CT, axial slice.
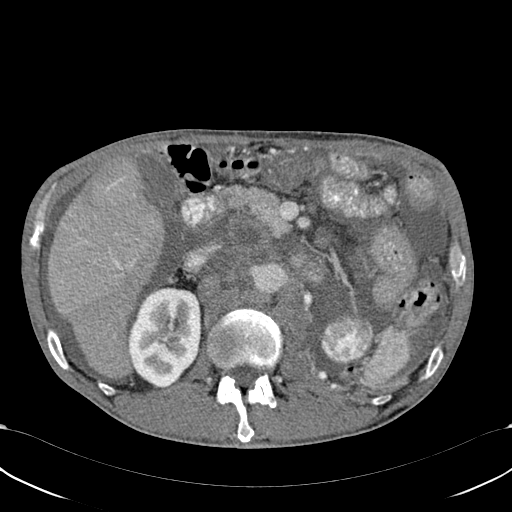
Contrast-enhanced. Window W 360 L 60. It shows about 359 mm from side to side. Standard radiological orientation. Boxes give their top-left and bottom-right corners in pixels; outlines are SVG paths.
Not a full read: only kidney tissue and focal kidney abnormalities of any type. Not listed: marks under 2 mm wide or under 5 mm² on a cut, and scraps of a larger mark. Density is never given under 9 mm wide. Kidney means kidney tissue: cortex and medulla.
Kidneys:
Right kidney x1=126 y1=288 x2=203 y2=389. The left kidney is absent.
No focal abnormality is marked in the right kidney on this image.